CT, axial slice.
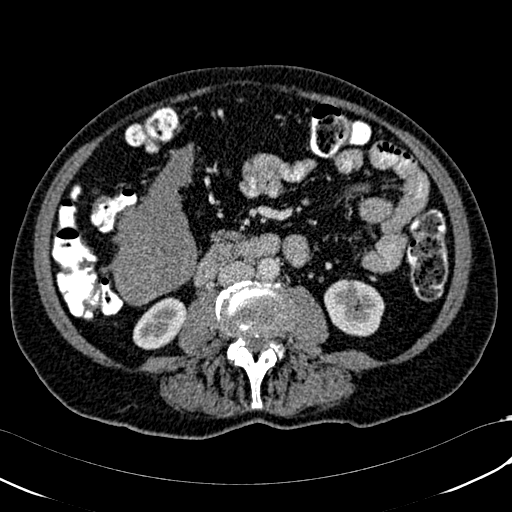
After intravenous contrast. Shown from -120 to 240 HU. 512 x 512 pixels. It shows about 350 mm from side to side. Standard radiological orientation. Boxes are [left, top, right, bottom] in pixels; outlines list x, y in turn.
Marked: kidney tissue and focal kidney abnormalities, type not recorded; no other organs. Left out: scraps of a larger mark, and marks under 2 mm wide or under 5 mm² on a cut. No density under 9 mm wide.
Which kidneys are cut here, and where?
Right kidney [131, 296, 186, 352], at the level of its lower third. Left kidney [324, 278, 386, 338], cut through its lower third.
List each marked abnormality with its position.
No abnormality is recorded in either kidney on this cut.